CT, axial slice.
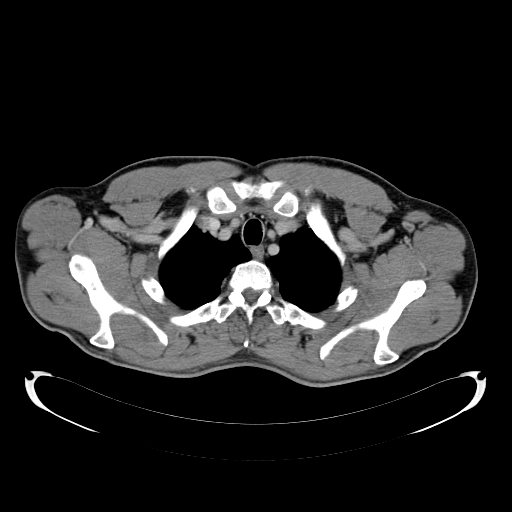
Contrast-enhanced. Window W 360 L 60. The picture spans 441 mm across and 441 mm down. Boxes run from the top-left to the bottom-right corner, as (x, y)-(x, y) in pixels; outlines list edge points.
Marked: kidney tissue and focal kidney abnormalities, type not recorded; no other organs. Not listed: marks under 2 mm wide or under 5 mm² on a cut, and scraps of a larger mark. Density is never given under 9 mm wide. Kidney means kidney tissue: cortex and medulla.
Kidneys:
This slice is roughly 27 cm above the level of the kidneys and shows no kidney.